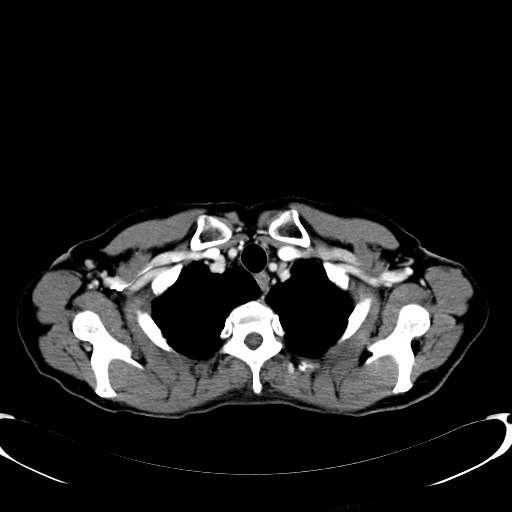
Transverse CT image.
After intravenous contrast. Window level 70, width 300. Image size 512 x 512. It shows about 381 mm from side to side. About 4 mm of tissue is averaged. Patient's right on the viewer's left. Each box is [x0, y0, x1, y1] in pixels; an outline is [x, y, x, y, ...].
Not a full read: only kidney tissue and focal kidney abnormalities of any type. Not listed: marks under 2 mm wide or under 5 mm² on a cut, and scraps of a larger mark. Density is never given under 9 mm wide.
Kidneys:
No kidney is on this slice, which lies roughly 26 cm above the level of the kidneys.